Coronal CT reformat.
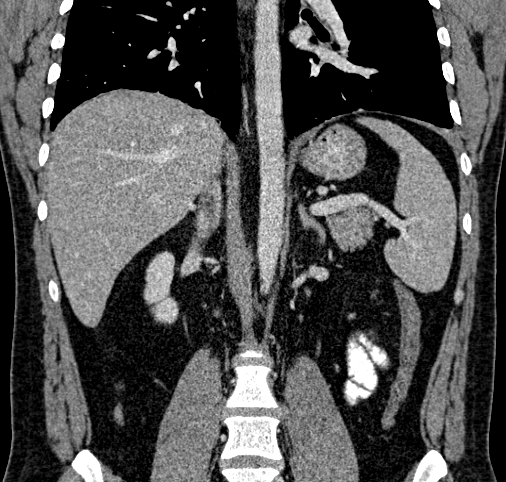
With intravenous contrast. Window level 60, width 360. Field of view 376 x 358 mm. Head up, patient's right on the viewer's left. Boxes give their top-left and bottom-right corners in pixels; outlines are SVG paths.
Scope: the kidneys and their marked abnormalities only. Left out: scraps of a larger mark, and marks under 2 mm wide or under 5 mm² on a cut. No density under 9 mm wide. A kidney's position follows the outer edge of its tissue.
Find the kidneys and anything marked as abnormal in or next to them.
The right renal parenchyma is at x1=144 y1=250 x2=179 y2=324. No left kidney on this image.
The right kidney shows no marked focal lesion here.